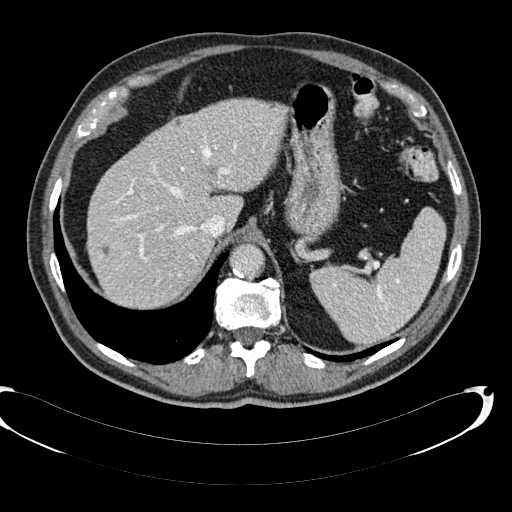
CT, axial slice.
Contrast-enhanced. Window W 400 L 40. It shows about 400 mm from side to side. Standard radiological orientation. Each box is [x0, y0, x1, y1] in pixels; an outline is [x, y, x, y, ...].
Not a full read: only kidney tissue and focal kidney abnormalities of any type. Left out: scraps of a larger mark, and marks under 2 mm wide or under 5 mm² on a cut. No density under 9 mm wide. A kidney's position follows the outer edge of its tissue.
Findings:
The slice lies above the level of the kidney, by about 3 cm; no kidney tissue is cut.